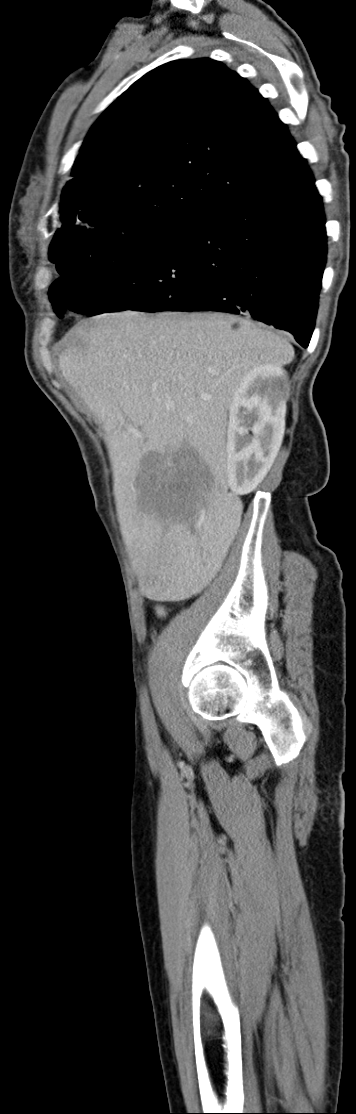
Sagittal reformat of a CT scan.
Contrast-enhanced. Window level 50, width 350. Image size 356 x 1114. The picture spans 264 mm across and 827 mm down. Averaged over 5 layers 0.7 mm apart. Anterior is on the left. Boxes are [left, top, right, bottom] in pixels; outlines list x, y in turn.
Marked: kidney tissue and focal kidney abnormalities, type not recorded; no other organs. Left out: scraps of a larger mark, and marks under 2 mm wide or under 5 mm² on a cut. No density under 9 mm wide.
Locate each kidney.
Right kidney tissue: outline [262, 365, 277, 365, 284, 370, 284, 373, 281, 376, 268, 377, 264, 380, 261, 383, 265, 392, 260, 393, 258, 395, 262, 399, 266, 399, 273, 408, 277, 406, 279, 402, 287, 400, 285, 431, 279, 454, 276, 458, 274, 465, 265, 476, 262, 483, 249, 494, 238, 494, 233, 491, 229, 485, 227, 474, 228, 431, 232, 397, 235, 388, 243, 377, 253, 368].
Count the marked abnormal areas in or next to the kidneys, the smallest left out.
One.
- 2.8 x 2.4 cm lesion of the right kidney, posterior part, at [257, 372, 292, 410]; attenuation near 60 HU, hypodense to the adjacent parenchyma (125 HU).